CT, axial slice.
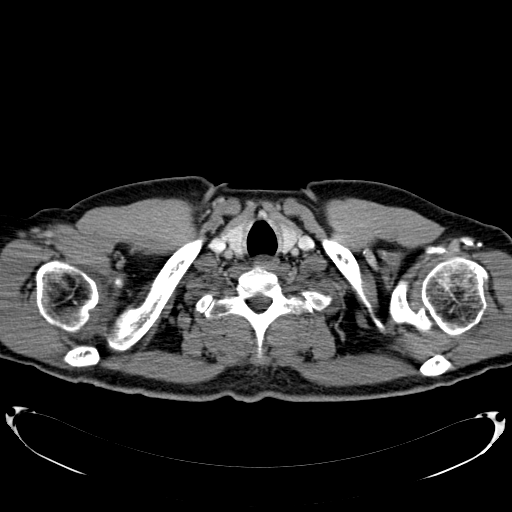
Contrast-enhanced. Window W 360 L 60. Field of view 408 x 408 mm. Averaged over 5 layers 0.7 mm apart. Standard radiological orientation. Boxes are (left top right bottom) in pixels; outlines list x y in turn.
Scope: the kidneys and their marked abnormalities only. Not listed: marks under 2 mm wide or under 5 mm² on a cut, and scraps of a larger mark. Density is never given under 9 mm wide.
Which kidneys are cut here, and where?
The slice lies above the level of the kidneys, by roughly 31 cm; no kidney tissue is cut.
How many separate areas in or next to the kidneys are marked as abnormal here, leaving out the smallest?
None.